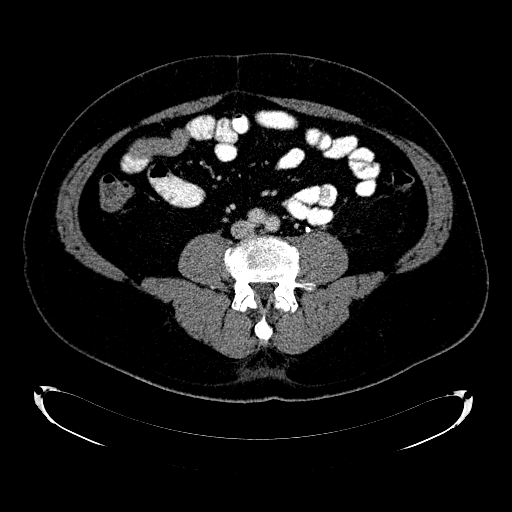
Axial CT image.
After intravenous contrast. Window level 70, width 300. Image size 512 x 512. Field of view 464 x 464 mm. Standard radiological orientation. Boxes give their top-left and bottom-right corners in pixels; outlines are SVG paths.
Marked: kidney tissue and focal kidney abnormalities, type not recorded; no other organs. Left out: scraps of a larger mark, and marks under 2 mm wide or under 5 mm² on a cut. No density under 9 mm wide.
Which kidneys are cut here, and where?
The slice lies below the level of the kidneys, by less than 3 cm; no kidney tissue is cut.
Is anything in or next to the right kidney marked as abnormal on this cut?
No.
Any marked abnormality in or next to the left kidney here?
No.